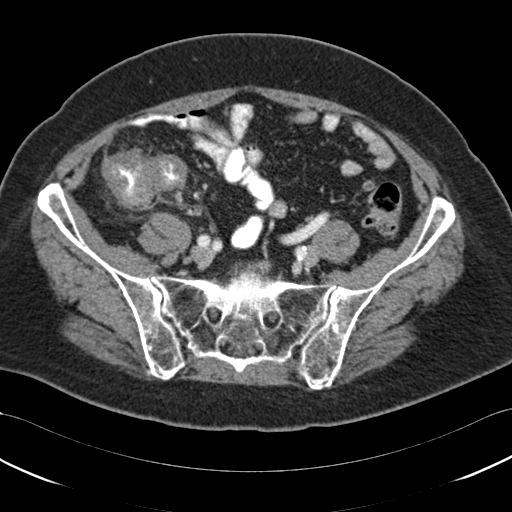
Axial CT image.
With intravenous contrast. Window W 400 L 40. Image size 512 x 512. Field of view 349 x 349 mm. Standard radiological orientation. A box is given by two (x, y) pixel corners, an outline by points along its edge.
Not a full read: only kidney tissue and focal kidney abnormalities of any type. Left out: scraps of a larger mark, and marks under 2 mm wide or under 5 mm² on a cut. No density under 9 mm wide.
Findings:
This slice is roughly 7 cm below the level of the kidneys and shows no kidney.